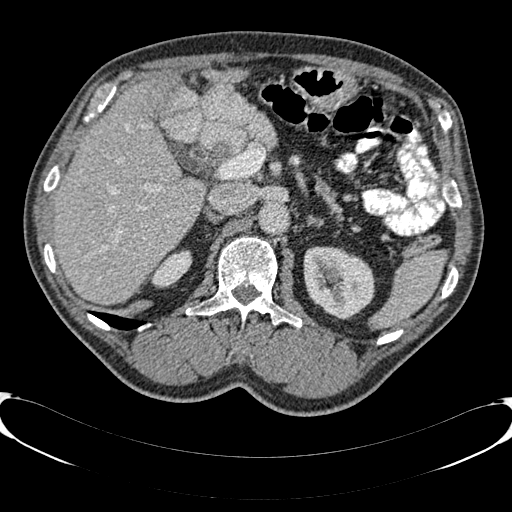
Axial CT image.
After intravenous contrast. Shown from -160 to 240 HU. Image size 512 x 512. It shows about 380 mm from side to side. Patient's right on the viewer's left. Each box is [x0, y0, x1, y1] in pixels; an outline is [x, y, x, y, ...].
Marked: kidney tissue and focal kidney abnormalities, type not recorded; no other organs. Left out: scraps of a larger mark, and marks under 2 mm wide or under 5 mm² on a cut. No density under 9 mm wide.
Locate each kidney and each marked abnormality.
Right kidney tissue: [151, 249, 195, 290], cut through its upper pole. Left kidney tissue: [302, 245, 376, 320], at the level of its upper pole.
No focal abnormality is marked in either kidney on this image.